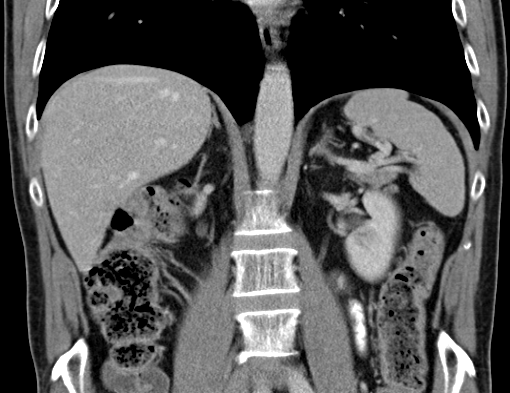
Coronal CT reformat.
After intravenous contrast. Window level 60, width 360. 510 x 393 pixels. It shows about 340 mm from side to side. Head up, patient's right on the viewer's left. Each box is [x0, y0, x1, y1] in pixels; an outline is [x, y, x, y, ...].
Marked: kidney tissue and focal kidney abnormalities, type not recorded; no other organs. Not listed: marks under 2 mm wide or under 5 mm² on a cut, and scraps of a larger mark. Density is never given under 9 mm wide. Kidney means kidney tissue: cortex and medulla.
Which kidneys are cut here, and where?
No right kidney on this image. Left kidney tissue: outline [370, 190, 382, 192, 388, 196, 396, 205, 399, 213, 399, 232, 396, 240, 396, 247, 394, 249, 393, 259, 388, 268, 387, 273, 382, 278, 374, 282, 366, 281, 355, 272, 349, 262, 345, 249, 346, 237, 351, 235, 356, 228, 364, 223, 370, 217, 364, 203, 365, 195].
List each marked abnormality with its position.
No focal abnormality is marked in the left kidney on this image.